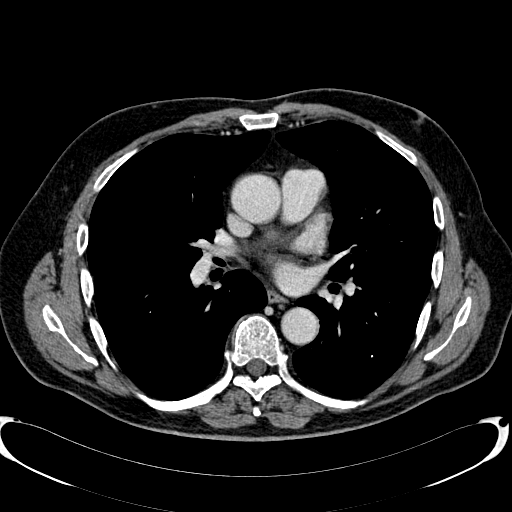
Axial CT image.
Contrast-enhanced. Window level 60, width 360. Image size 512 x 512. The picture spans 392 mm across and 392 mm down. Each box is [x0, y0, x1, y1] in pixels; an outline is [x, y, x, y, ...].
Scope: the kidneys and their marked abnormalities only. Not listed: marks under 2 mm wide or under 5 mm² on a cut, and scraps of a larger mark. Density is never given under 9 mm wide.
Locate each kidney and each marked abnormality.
The slice lies above the level of the kidneys, by roughly 14 cm; no kidney tissue is cut.